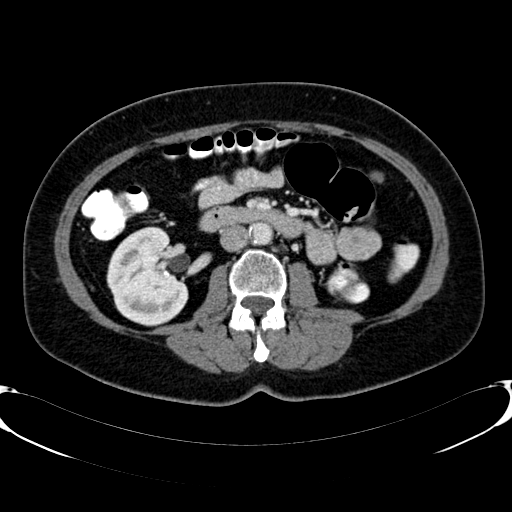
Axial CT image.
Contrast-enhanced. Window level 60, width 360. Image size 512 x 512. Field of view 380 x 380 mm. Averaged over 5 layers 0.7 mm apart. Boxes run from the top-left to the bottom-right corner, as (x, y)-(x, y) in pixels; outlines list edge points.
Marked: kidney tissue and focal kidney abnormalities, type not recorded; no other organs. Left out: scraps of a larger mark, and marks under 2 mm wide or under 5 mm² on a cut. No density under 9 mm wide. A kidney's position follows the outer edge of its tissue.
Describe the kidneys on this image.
The right renal parenchyma is at (106, 225)-(191, 328), at the level of its mid portion. The left kidney is absent.
No focal abnormality is marked in the right kidney on this image.